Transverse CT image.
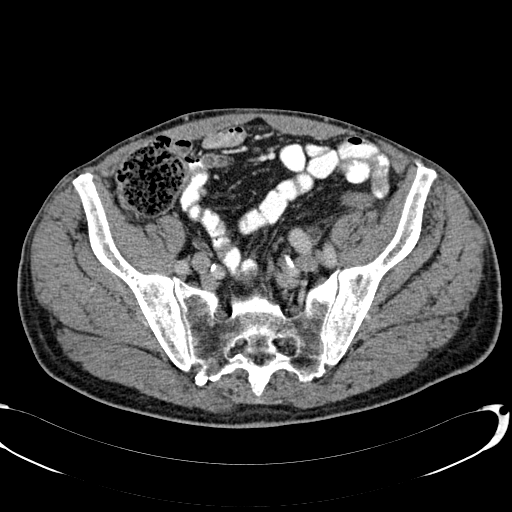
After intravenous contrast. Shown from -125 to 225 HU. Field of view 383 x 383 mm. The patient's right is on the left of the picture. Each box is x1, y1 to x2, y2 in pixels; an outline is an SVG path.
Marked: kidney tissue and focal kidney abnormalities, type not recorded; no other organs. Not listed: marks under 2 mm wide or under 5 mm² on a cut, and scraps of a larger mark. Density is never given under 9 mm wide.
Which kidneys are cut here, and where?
No kidney is on this slice, which lies roughly 3 cm below the level of the kidneys.
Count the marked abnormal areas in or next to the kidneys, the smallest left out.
None.